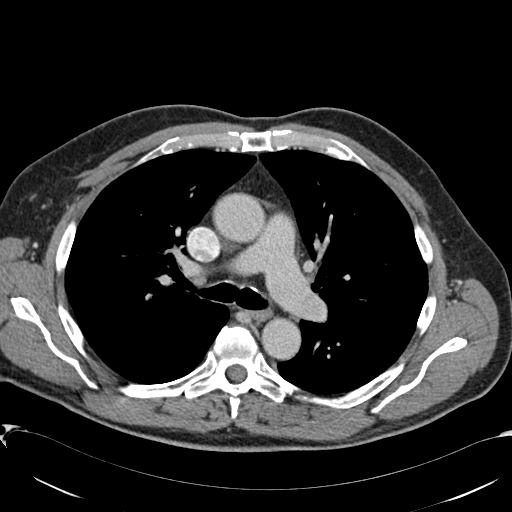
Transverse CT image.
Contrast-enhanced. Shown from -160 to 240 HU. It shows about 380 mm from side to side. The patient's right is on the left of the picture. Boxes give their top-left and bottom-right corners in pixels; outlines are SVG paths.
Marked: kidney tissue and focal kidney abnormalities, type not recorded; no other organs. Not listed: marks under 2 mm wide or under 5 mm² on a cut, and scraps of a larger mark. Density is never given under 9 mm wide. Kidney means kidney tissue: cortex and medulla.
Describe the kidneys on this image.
This slice is roughly 18 cm above the level of the kidney and shows no kidney.